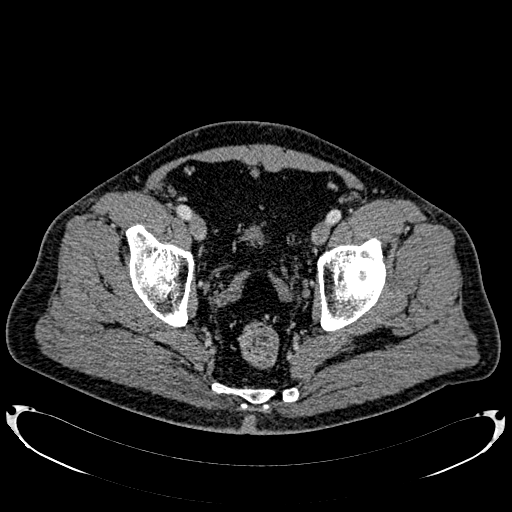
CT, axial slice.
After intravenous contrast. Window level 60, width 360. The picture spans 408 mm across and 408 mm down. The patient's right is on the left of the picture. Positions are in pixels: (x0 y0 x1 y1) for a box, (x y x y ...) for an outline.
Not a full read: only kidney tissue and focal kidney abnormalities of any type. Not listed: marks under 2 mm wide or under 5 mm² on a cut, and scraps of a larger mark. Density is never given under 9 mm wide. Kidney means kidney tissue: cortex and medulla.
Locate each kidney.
This slice is about 12 cm below the level of the kidneys and shows no kidney.
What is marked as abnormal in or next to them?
None.